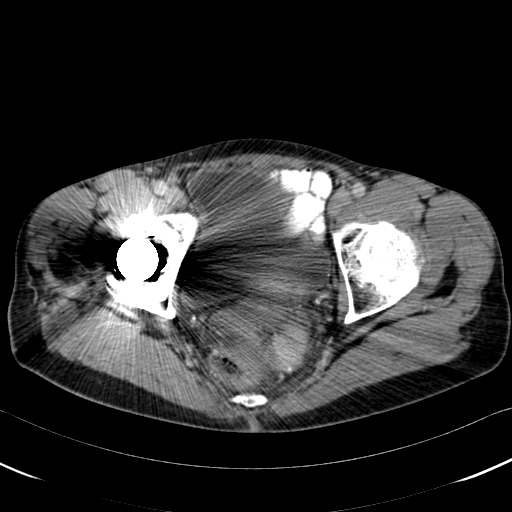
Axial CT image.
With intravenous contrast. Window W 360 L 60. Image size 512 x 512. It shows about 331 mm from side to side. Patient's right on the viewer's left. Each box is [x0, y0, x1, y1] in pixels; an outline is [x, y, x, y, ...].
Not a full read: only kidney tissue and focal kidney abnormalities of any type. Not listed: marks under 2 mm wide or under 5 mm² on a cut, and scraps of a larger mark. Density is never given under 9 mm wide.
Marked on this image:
No kidney is on this slice, which lies about 9 cm below the level of the kidneys.